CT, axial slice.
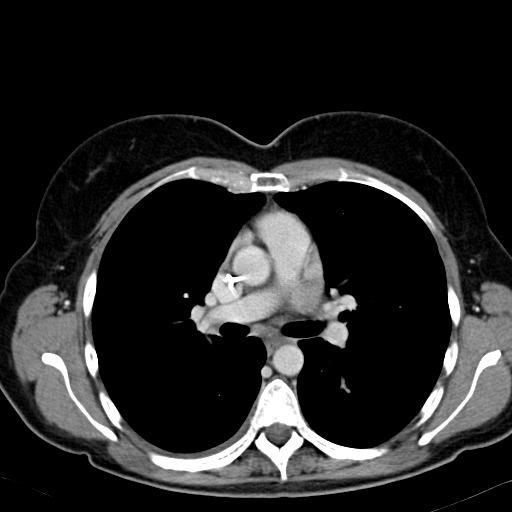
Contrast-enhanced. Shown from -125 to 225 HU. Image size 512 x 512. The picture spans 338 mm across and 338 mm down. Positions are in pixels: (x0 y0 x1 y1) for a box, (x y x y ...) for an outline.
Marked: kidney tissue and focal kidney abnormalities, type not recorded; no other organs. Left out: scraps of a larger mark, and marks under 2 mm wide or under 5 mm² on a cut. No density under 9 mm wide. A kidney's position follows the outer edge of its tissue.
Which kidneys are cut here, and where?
The slice lies above the level of the kidneys, by about 13 cm; no kidney tissue is cut.
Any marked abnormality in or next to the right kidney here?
No.
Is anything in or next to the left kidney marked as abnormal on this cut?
No.